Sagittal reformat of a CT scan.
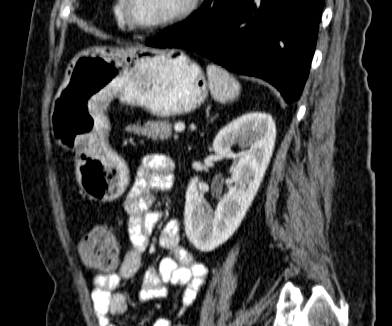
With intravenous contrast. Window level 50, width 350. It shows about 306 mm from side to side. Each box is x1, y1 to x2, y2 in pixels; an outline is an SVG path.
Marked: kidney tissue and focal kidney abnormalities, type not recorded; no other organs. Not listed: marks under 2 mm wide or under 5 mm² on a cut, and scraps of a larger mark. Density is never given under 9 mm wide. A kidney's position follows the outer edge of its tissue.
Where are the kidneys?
The left renal parenchyma is at x1=183 y1=111 x2=278 y2=254.
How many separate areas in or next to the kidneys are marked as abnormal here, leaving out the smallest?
None to list on this cut.